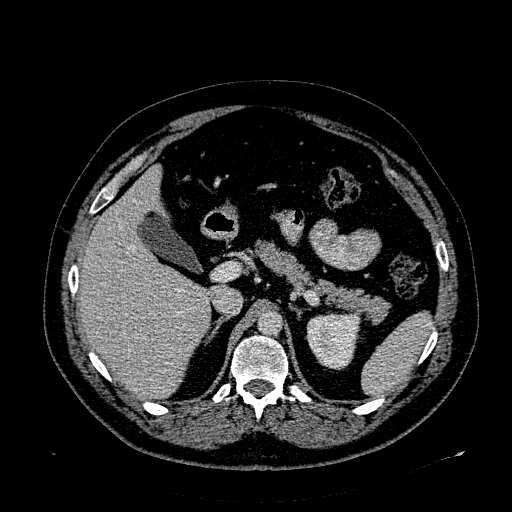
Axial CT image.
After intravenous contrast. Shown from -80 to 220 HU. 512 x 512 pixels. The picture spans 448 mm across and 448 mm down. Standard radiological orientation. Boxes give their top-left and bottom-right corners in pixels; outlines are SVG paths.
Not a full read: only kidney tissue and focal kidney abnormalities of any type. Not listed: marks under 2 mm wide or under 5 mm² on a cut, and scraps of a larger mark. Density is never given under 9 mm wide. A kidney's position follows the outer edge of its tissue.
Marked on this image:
No right kidney on this image. Left kidney tissue: outline M345 315L354 316L357 319V332L352 345V357L350 363L347 365L340 368H331L326 366L315 356L307 338V327L310 321L316 317Z; the slice crosses its upper third.
No focal abnormality is marked in the left kidney on this image.